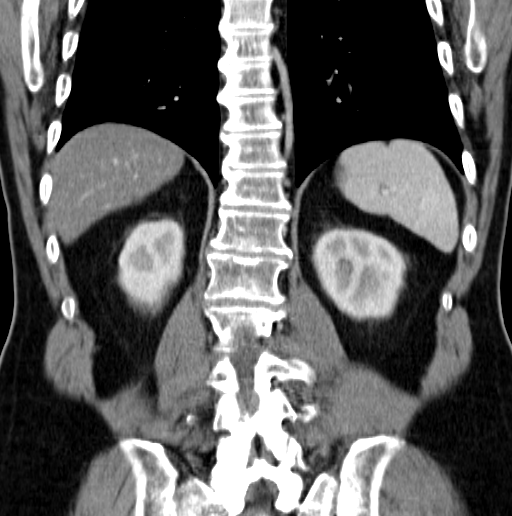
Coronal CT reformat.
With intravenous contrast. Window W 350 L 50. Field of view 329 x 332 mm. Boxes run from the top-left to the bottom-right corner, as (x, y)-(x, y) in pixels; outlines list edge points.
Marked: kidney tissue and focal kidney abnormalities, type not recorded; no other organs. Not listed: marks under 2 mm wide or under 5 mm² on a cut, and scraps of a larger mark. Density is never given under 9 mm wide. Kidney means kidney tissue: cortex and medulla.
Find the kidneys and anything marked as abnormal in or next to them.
Right kidney tissue: outline (164, 218) (172, 220) (180, 226) (182, 236) (182, 254) (180, 260) (181, 271) (176, 283) (167, 288) (164, 296) (160, 301) (151, 302) (149, 304) (139, 304) (132, 299) (125, 288) (119, 284) (122, 280) (119, 274) (118, 260) (122, 255) (125, 242) (137, 225) (144, 222) (160, 220). Left kidney tissue: outline (328, 229) (366, 229) (380, 236) (387, 241) (391, 247) (397, 249) (403, 264) (403, 279) (401, 289) (399, 291) (396, 301) (387, 315) (376, 319) (355, 319) (345, 311) (338, 308) (322, 288) (321, 281) (318, 275) (314, 248) (318, 241) (320, 240) (323, 232).
No abnormality is recorded in either kidney on this cut.